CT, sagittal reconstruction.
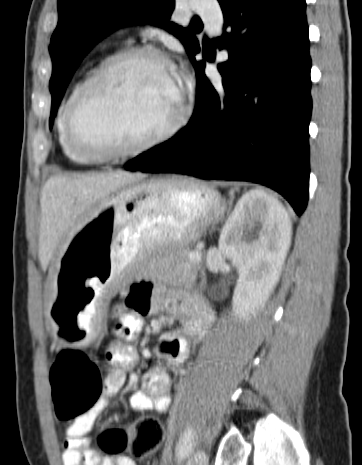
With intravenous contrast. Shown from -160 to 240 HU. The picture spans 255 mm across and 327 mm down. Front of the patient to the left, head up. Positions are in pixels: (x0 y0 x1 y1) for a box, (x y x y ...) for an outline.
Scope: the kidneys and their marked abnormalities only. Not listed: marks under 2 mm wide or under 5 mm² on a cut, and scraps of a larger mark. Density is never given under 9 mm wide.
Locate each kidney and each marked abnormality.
Left kidney tissue: (217 186 294 316).
The left kidney shows no marked lesion here.